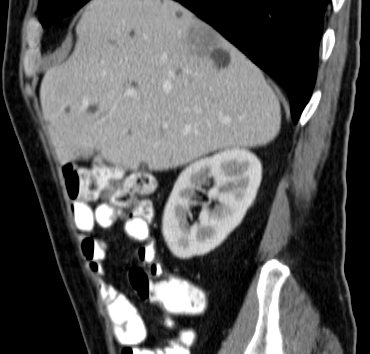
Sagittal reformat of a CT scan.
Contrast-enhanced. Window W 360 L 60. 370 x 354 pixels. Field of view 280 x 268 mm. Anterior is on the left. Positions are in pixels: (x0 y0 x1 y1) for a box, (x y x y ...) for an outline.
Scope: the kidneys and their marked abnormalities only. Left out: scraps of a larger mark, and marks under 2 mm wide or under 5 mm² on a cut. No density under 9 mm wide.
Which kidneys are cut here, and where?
The right renal parenchyma is at (160 147 264 261).
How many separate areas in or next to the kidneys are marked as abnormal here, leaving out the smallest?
None to list on this cut.